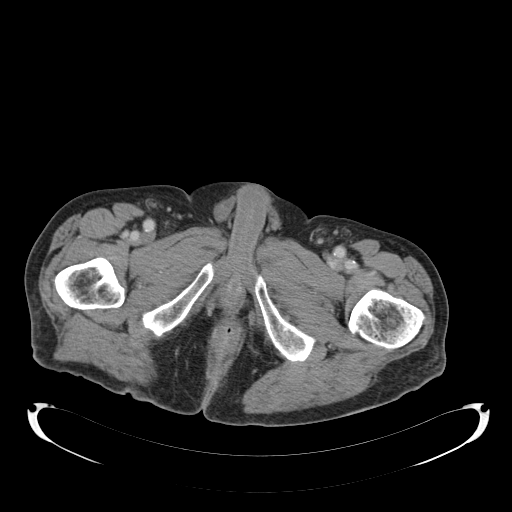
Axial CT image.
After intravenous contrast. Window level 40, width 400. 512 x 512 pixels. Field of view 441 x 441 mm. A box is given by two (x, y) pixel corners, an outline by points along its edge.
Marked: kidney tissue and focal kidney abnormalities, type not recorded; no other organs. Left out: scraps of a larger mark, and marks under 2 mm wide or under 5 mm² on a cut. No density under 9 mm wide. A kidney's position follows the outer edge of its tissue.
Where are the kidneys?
This slice is about 19 cm below the level of the kidneys and shows no kidney.
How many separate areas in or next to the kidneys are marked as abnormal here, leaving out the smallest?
None.